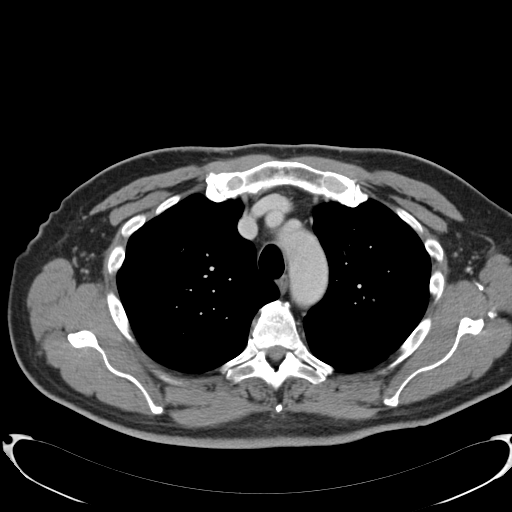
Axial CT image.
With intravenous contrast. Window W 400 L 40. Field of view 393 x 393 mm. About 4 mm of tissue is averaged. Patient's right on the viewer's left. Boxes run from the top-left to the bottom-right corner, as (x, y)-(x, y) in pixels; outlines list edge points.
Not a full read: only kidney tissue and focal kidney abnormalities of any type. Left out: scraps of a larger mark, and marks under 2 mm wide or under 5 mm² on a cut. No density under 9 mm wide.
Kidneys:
This slice is about 23 cm above the level of the kidneys and shows no kidney.